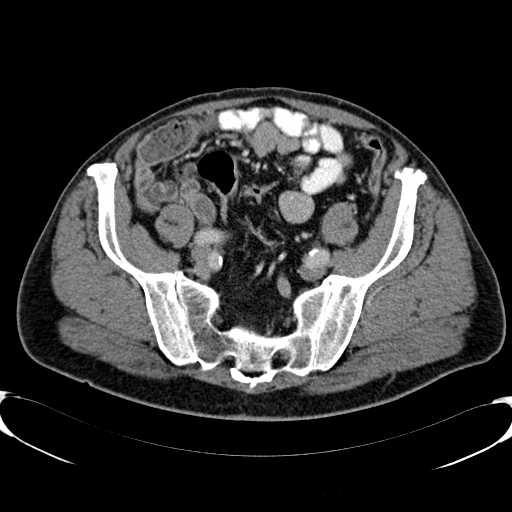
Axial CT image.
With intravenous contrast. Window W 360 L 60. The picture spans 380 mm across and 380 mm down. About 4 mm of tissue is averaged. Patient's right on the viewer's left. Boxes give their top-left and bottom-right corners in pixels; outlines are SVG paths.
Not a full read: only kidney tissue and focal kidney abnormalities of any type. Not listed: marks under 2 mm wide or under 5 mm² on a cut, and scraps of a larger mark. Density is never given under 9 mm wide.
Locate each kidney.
This slice is about 8 cm below the level of the kidneys and shows no kidney.
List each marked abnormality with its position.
None.